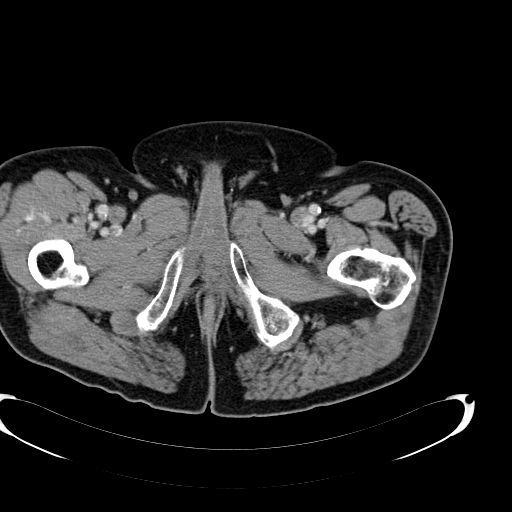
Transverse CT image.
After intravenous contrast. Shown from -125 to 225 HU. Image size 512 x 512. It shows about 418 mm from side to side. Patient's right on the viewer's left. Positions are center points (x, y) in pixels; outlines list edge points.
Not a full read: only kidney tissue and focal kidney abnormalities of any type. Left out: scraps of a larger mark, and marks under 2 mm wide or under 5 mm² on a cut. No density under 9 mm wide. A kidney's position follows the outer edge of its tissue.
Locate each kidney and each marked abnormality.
No kidney is on this slice, which lies roughly 20 cm below the level of the kidneys.